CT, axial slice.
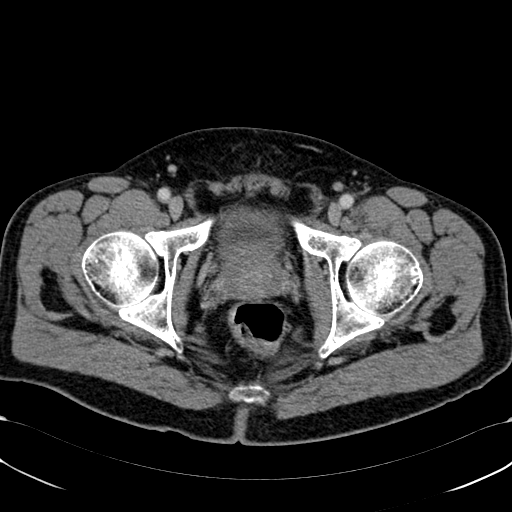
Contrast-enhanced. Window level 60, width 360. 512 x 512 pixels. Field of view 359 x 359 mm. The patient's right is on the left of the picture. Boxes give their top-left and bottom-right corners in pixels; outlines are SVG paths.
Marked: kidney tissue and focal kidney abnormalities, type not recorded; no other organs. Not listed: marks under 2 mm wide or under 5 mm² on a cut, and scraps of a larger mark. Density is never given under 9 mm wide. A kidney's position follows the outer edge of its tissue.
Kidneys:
This slice is roughly 16 cm below the level of the kidneys and shows no kidney.